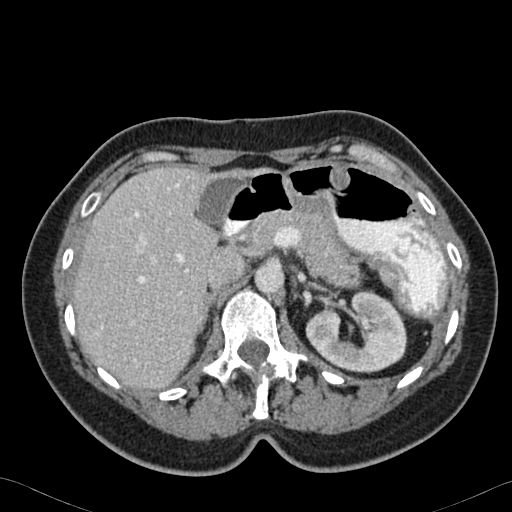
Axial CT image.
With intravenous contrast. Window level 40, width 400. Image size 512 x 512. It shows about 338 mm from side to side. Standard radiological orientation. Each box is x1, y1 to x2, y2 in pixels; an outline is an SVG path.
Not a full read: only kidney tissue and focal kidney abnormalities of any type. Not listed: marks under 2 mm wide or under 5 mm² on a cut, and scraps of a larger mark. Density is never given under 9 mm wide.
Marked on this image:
The right kidney ends at about this level. Left kidney x1=303 y1=290 x2=408 y2=374.
The left kidney shows no marked focal lesion here.